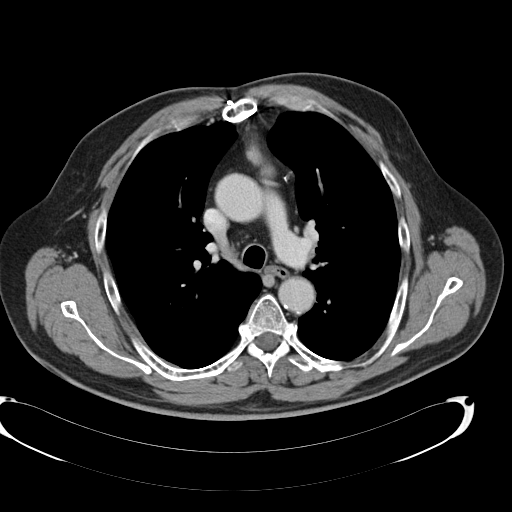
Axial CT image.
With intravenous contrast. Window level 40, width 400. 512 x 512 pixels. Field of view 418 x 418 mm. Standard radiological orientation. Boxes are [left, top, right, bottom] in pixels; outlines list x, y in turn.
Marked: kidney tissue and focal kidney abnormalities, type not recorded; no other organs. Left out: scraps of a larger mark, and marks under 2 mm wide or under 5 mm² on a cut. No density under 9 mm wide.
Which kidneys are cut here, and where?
This slice is about 18 cm above the level of the kidneys and shows no kidney.
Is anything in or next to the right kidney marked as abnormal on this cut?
No.
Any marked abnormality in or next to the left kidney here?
No.